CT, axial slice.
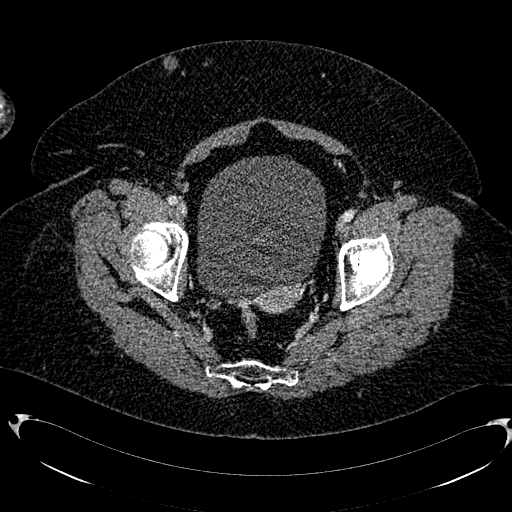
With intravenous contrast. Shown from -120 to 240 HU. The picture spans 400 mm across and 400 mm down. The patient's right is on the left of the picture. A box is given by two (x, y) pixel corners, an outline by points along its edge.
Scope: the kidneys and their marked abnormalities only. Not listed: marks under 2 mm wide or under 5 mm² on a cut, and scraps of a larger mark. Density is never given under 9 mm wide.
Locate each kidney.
No kidney is on this slice, which lies about 11 cm below the level of the kidneys.
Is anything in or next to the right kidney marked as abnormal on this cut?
No.
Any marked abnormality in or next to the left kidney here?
No.